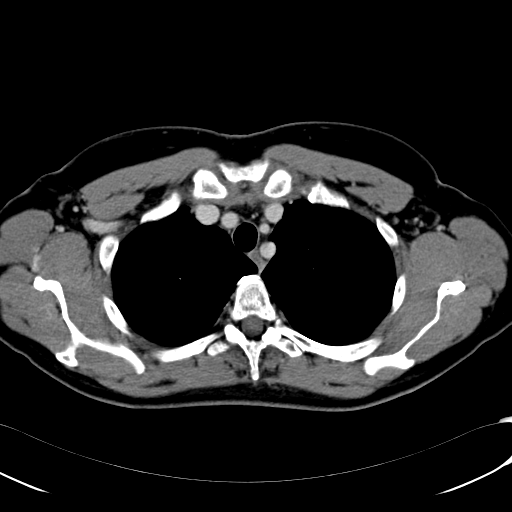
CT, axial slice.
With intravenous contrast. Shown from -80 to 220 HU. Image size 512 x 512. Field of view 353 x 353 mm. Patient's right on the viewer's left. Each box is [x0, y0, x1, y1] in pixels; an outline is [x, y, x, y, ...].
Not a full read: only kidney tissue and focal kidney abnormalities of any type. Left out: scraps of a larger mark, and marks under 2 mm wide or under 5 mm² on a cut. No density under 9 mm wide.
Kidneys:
This slice is about 22 cm above the level of the kidneys and shows no kidney.